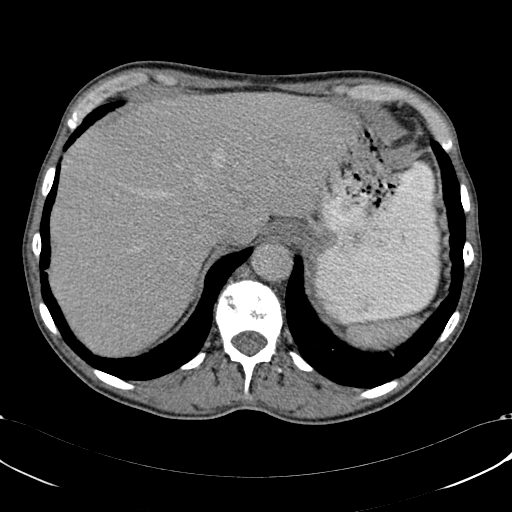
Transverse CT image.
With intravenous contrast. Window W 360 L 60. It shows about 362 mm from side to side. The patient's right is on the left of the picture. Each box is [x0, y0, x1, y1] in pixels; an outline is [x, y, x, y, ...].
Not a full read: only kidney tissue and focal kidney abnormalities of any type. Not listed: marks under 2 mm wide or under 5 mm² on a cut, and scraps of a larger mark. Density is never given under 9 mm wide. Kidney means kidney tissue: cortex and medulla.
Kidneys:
The slice lies above the level of the kidneys, by less than 3 cm; no kidney tissue is cut.